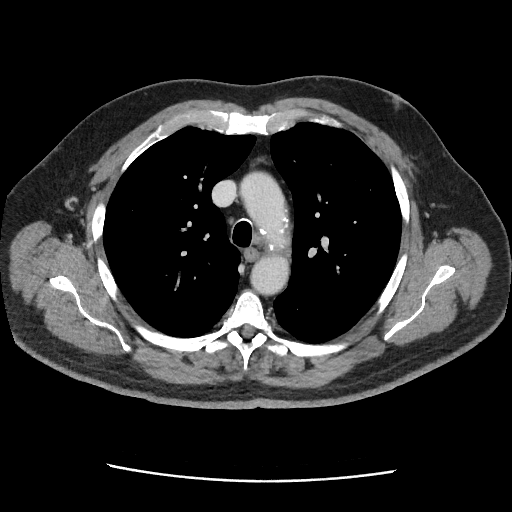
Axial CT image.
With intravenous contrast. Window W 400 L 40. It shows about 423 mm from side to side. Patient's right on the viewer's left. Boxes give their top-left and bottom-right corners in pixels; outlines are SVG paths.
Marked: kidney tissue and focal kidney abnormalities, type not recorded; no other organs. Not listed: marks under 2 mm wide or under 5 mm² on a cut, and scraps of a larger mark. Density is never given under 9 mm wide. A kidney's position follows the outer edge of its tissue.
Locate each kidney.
The slice lies above the level of the kidneys, by about 19 cm; no kidney tissue is cut.
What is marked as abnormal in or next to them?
None.